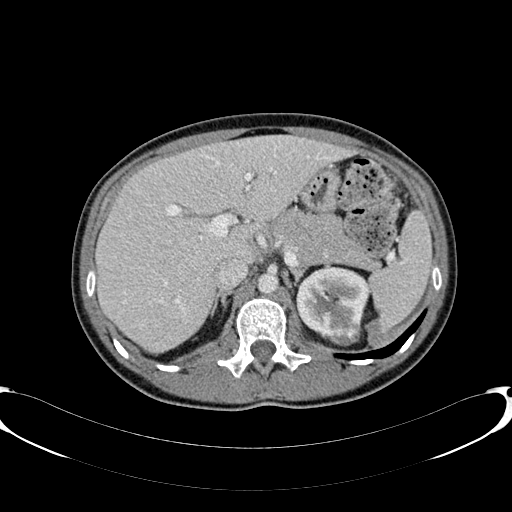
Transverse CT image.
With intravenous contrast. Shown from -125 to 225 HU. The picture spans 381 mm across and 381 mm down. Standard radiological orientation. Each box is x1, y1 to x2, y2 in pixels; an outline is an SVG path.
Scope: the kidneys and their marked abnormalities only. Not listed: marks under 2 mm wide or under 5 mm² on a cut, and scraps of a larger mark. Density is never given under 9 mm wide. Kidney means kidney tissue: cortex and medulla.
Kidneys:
This cut lies at the very end of the right kidney. Left kidney tissue: outline M330 268H342L356 272L365 280L368 289V296L362 317L360 319V326L355 325L349 327L342 332V336H335L328 339L308 326L300 317L297 306V294L300 285L303 281L323 269Z.
| Finding and side | Description | Size on this cut | Attenuation | Position |
|---|---|---|---|---|
| abnormality, left kidney | posterolateral part | 5.6 x 2.0 cm | about 75 HU inside, darker than the nearby kidney tissue (about 105 HU) | outline M373 320L382 322L383 327L385 329H390L398 323H403V325L390 339L377 347H372L369 345L367 341L369 335L365 333L366 331L364 330H360L358 341L353 342L348 346L340 347L329 341L330 337L341 336L342 331L344 329L354 325H358L360 329H364L366 324Z |